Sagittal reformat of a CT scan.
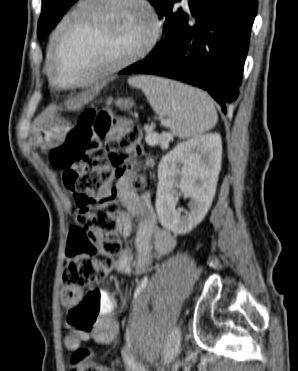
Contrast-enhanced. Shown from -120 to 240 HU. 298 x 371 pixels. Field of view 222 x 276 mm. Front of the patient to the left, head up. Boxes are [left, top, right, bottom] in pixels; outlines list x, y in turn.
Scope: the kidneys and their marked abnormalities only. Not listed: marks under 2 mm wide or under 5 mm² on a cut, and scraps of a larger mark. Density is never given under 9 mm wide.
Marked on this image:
The left renal parenchyma is at [153, 131, 225, 238].
No focal abnormality is marked in the left kidney on this image.